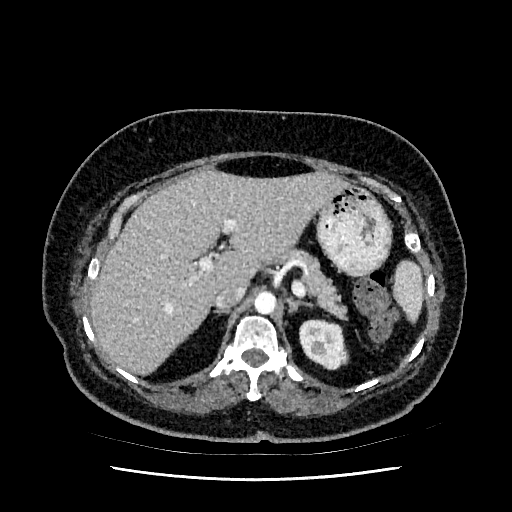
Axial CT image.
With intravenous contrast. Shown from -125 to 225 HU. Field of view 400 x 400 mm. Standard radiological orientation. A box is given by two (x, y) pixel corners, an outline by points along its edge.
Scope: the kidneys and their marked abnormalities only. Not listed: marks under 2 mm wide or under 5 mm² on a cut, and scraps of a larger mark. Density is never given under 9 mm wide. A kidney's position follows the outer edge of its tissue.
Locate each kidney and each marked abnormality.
This cut lies at the very end of the right kidney. Left kidney (298, 318)-(350, 371); the slice crosses its upper pole.
The left kidney shows no marked abnormality here.